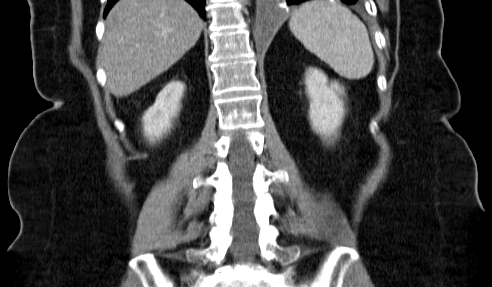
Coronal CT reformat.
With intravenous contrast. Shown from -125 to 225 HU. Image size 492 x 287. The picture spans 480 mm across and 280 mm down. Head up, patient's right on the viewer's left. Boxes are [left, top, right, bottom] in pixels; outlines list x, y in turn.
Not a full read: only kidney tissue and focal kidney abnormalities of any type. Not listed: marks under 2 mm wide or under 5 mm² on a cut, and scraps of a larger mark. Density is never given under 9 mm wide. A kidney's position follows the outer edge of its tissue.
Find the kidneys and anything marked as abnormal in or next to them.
Right kidney tissue: outline [172, 82, 180, 82, 184, 85, 184, 89, 183, 94, 178, 103, 178, 109, 172, 118, 171, 125, 164, 135, 162, 135, 159, 138, 147, 138, 145, 134, 145, 125, 143, 122, 145, 117, 144, 114, 148, 111, 151, 106, 154, 105, 161, 91]. Left kidney tissue: outline [313, 68, 319, 69, 326, 76, 327, 81, 329, 83, 334, 82, 341, 87, 344, 103, 344, 116, 335, 134, 322, 134, 315, 129, 309, 117, 310, 99, 308, 97, 306, 79, 310, 69].
No focal abnormality is recorded in either kidney on this cut.